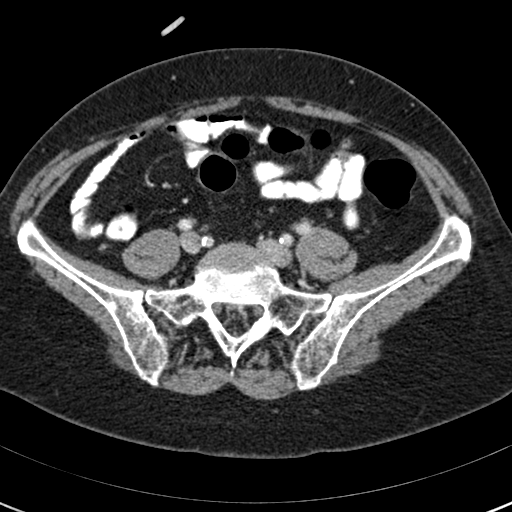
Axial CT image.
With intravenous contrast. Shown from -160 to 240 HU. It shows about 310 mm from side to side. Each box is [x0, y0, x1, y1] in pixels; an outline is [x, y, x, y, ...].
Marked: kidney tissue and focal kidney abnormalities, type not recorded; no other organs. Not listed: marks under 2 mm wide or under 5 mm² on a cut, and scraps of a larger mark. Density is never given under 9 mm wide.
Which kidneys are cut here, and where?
No kidney is on this slice, which lies about 9 cm below the level of the kidneys.
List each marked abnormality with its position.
None.